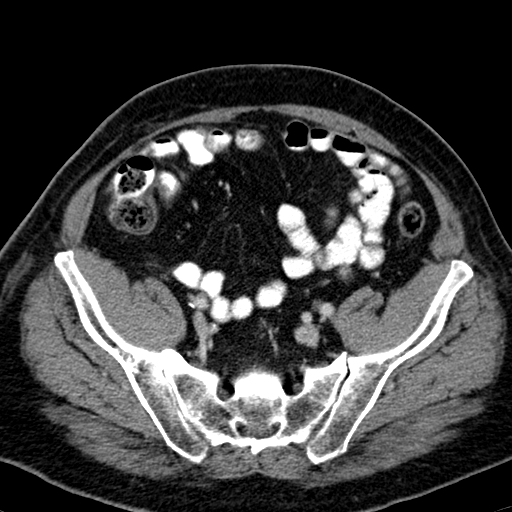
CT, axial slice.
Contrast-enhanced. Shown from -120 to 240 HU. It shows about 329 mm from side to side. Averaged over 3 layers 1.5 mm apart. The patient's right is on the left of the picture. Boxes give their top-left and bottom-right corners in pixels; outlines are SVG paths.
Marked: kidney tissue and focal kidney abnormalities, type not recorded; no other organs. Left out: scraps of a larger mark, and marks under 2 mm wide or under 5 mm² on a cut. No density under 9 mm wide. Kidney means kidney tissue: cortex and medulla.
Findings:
No kidney is on this slice, which lies roughly 8 cm below the level of the kidneys.